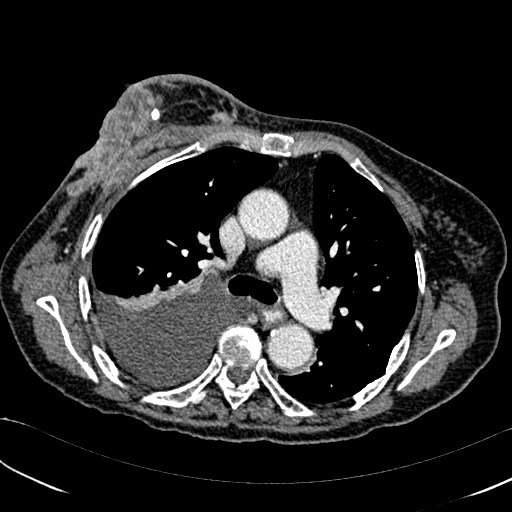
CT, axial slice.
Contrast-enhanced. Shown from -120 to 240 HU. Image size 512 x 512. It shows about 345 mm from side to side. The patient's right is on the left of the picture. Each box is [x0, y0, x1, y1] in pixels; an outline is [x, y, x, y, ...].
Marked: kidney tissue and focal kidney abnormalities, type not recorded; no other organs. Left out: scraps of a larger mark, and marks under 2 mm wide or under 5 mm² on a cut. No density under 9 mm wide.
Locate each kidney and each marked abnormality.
The slice lies above the level of the kidney, by about 15 cm; no kidney tissue is cut.